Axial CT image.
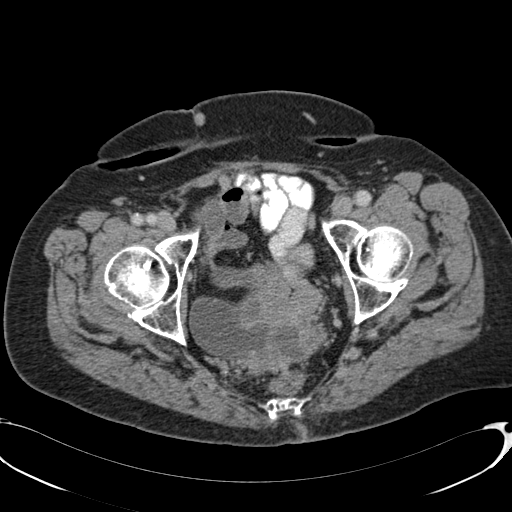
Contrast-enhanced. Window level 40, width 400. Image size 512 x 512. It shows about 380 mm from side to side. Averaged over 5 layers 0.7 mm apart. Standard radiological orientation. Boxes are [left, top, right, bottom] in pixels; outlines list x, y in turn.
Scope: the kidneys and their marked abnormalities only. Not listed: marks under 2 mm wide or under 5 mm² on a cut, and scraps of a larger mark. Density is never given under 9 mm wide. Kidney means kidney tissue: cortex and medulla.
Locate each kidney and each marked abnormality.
The slice lies below the level of the kidneys, by roughly 12 cm; no kidney tissue is cut.